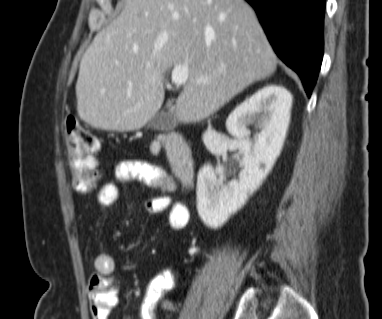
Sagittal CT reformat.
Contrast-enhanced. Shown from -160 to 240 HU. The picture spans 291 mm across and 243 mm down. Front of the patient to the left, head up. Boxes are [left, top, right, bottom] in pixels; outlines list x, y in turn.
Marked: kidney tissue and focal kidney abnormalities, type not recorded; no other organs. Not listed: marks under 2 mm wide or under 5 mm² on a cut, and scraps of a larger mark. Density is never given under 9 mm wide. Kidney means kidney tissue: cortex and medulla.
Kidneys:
Right kidney tissue: outline [267, 85, 280, 86, 286, 89, 292, 96, 292, 105, 290, 110, 288, 128, 280, 154, 271, 171, 261, 183, 258, 189, 252, 193, 247, 198, 244, 204, 233, 213, 221, 226, 218, 228, 210, 228, 201, 220, 198, 213, 197, 181, 199, 172, 204, 165, 211, 165, 217, 172, 215, 177, 218, 181, 218, 185, 220, 188, 223, 183, 226, 184, 230, 181, 240, 180, 240, 173, 242, 170, 242, 155, 238, 150, 238, 144, 242, 140, 242, 139, 233, 137, 228, 130, 227, 120, 240, 104, 242, 104, 244, 101, 253, 96].
6 by 5 mm abnormality of the right kidney, posterior middle third, at [258, 161, 267, 170].